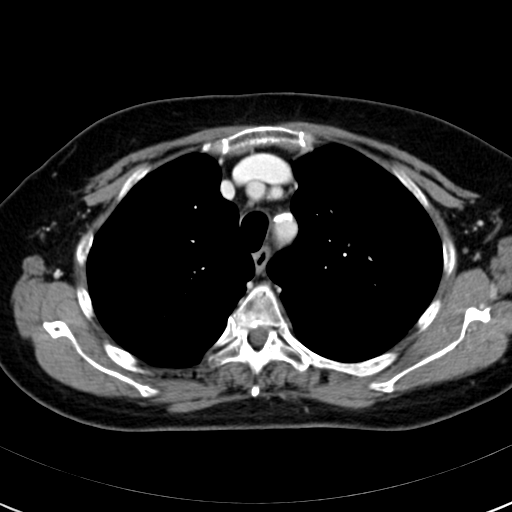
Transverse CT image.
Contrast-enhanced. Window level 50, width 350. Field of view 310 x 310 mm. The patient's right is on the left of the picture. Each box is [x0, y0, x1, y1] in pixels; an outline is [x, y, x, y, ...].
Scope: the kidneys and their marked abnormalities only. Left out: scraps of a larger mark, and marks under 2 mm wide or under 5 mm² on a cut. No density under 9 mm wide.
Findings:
No kidney is on this slice, which lies roughly 19 cm above the level of the kidneys.